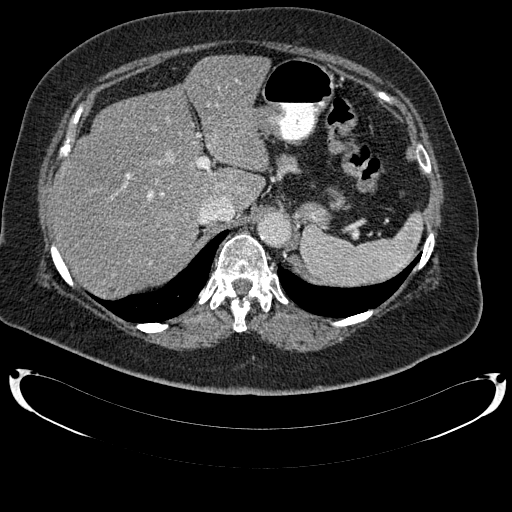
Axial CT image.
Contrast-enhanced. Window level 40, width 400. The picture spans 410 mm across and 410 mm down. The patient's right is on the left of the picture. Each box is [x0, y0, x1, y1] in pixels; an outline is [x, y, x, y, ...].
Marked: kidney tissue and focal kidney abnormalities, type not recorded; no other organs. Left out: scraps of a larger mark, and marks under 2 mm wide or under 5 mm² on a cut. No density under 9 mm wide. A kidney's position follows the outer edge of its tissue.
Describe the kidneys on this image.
No kidney is on this slice, which lies about 5 cm above the level of the kidney.